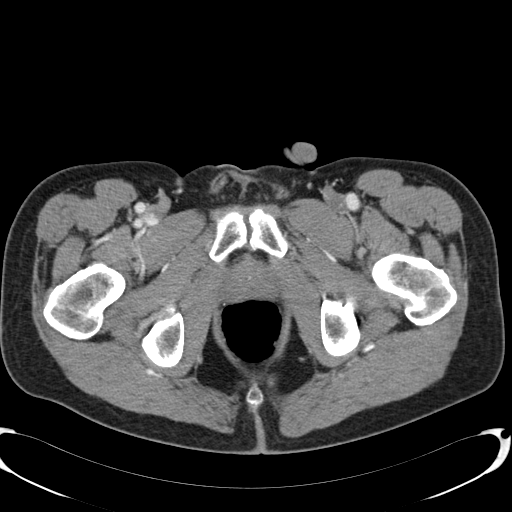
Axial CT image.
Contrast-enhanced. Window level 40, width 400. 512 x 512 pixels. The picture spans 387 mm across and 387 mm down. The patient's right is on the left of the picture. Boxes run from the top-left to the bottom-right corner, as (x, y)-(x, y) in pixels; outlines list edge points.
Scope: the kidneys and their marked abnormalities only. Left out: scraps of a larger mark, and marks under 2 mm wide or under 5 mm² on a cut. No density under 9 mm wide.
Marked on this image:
No kidney is on this slice, which lies about 25 cm below the level of the kidney.